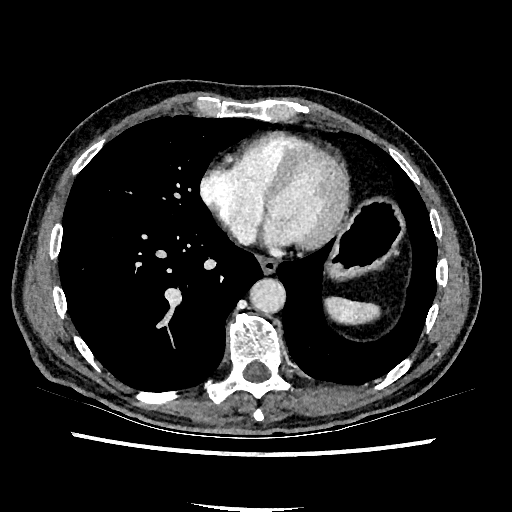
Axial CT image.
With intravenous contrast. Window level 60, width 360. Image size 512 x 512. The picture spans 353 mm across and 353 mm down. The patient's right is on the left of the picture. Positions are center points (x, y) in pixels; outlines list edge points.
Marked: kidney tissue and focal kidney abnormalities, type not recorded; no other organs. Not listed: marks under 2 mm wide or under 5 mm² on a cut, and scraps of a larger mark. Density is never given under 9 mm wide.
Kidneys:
This slice is about 6 cm above the level of the kidneys and shows no kidney.